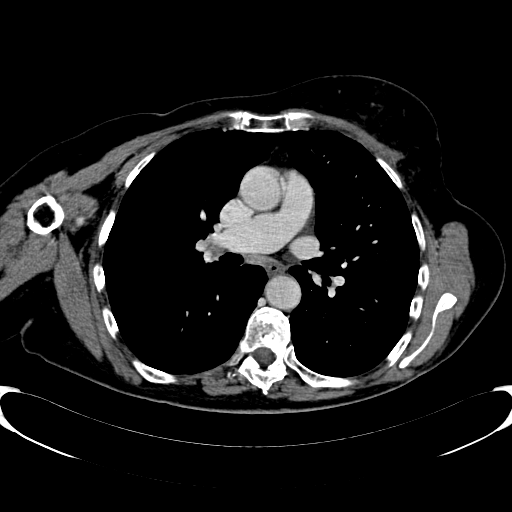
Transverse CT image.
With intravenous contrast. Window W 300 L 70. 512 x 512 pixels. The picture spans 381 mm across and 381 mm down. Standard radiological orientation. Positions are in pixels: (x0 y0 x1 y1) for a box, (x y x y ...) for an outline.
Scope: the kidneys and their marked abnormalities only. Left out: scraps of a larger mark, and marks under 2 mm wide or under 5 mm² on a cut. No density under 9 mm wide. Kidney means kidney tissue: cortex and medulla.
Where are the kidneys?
This slice is roughly 10 cm above the level of the kidneys and shows no kidney.
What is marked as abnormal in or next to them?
None.